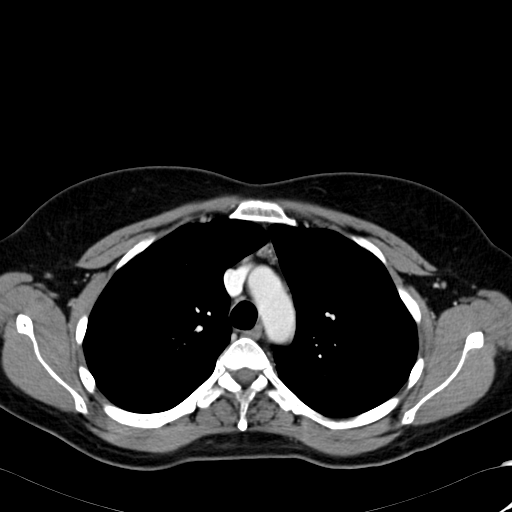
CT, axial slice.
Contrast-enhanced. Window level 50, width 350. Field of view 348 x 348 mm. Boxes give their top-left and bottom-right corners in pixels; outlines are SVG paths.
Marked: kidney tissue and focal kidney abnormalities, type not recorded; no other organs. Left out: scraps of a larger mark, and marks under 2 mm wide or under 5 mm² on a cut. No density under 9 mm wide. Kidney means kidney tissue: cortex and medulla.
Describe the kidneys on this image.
No kidney is on this slice, which lies about 18 cm above the level of the kidneys.